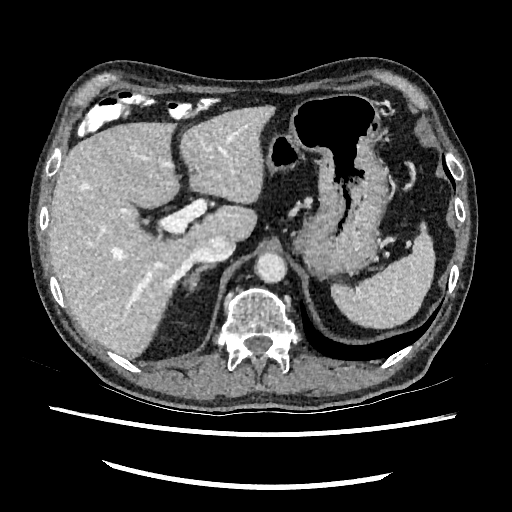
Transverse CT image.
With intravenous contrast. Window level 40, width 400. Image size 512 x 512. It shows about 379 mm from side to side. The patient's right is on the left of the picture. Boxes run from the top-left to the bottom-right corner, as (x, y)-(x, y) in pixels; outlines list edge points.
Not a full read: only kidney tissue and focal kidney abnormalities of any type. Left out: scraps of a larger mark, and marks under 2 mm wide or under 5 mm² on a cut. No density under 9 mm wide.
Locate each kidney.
No kidney is on this slice, which lies less than 3 cm above the level of the kidneys.
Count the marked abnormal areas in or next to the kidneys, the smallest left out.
None.